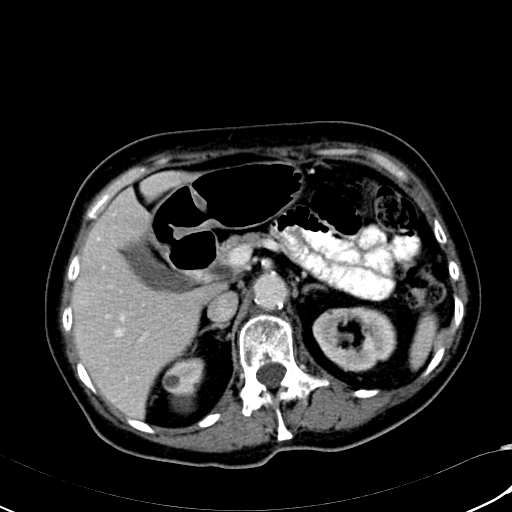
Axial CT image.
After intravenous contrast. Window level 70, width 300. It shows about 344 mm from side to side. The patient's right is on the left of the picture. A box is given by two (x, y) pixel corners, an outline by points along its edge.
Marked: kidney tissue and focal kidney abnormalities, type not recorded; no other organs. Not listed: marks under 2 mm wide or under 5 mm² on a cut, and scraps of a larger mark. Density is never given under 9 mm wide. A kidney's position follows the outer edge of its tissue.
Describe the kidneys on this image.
Right kidney tissue: outline (190, 359) (198, 359) (204, 362) (203, 379) (200, 384) (198, 383) (195, 384) (194, 386) (194, 389) (196, 391) (195, 394) (194, 395) (190, 394) (189, 396) (170, 395) (167, 390) (177, 385) (179, 382) (179, 378) (174, 375) (167, 375) (167, 372) (179, 362), at the level of its upper third. Left kidney tissue: outline (335, 308) (345, 308) (346, 310) (355, 310) (356, 308) (362, 308) (363, 310) (375, 311) (376, 313) (380, 313) (382, 316) (384, 316) (386, 319) (390, 321) (394, 332) (394, 347) (391, 353) (388, 355) (388, 357) (386, 357) (383, 360) (378, 360) (371, 368) (364, 369) (363, 371) (347, 371) (346, 369) (341, 368) (340, 366) (336, 365) (332, 360) (330, 360) (323, 353) (319, 343) (314, 338) (313, 324) (320, 314) (327, 312) (330, 315) (332, 315) (332, 311); the slice crosses its upper third.
| Finding and side | Description | Size on this cut | Attenuation | Position |
|---|---|---|---|---|
| focal lesion, right kidney | lateral part | 1.2 x 1.0 cm | attenuation near 20 HU, close to water in density | (161, 374)-(180, 390) |
| focal lesion, right kidney | posterior part | 2.0 x 1.4 cm | average density 10 HU, near water density | (167, 394)-(196, 415) |
| focal lesion, right kidney | under 5 mm on this cut | - | - | (193, 382)-(202, 391) |
| focal lesion, left kidney | under 5 mm on this cut | - | - | (326, 309)-(334, 316) |